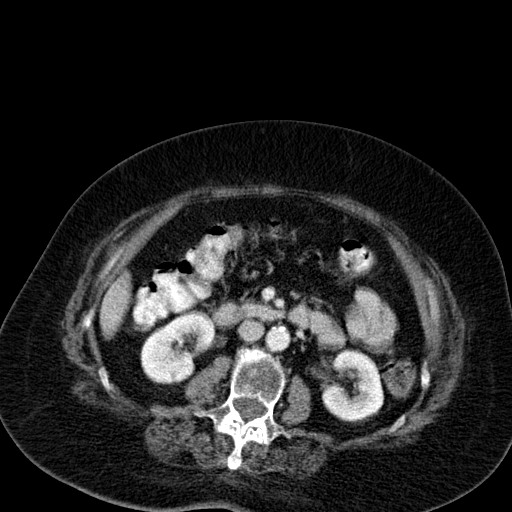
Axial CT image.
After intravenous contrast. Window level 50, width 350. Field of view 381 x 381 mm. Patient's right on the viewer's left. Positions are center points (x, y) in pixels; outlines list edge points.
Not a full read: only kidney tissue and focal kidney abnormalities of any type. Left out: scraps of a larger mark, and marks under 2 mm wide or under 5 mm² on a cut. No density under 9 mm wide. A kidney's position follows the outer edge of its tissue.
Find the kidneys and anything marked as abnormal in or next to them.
Right kidney tissue: outline (191, 313) (203, 314) (204, 316) (210, 318) (215, 328) (215, 336) (211, 345) (209, 345) (204, 351) (195, 352) (196, 343) (198, 342) (199, 337) (197, 335) (194, 335) (193, 333) (185, 335) (180, 340) (174, 341) (171, 347) (173, 351) (180, 353) (181, 355) (182, 355) (183, 353) (189, 353) (192, 356) (192, 366) (194, 368) (192, 369) (191, 375) (188, 378) (182, 380) (181, 382) (173, 383) (160, 383) (154, 379) (149, 378) (149, 376) (145, 372) (144, 367) (142, 366) (142, 348) (144, 347) (146, 340) (153, 333) (163, 328) (165, 325) (171, 323) (176, 318). Left kidney tissue: outline (345, 351) (363, 353) (364, 355) (370, 357) (374, 361) (376, 367) (378, 368) (380, 383) (382, 384) (384, 394) (384, 402) (382, 407) (375, 414) (364, 419) (360, 419) (359, 421) (347, 421) (346, 419) (337, 417) (336, 415) (331, 413) (325, 406) (323, 399) (324, 391) (329, 386) (334, 386) (335, 384) (337, 386) (343, 388) (345, 393) (350, 398) (352, 398) (353, 396) (359, 393) (359, 391) (357, 390) (359, 376) (357, 375) (357, 373) (352, 370) (340, 370) (339, 368) (336, 368) (336, 357) (341, 352); the slice crosses its mid portion.
No focal abnormality is recorded in either kidney on this cut.